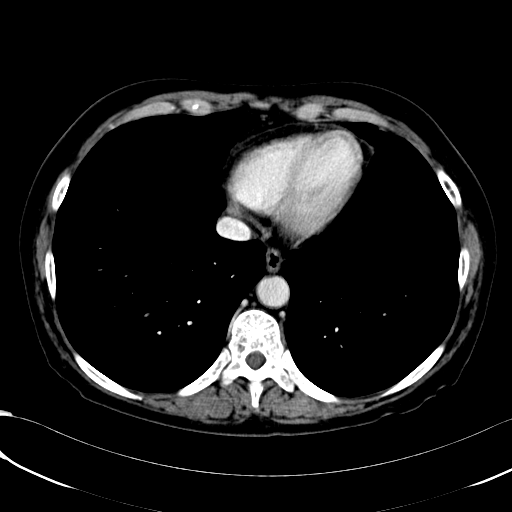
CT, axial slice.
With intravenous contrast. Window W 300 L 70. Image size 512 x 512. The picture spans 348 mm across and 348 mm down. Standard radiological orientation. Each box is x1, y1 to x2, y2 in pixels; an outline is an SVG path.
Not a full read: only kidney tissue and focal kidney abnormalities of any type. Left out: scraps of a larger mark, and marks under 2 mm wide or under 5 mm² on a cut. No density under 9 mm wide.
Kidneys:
This slice is roughly 6 cm above the level of the kidneys and shows no kidney.